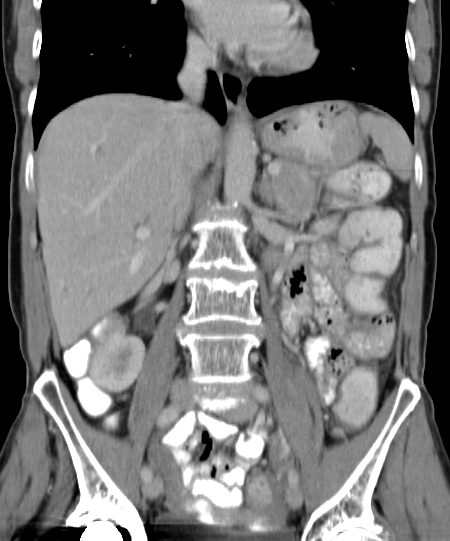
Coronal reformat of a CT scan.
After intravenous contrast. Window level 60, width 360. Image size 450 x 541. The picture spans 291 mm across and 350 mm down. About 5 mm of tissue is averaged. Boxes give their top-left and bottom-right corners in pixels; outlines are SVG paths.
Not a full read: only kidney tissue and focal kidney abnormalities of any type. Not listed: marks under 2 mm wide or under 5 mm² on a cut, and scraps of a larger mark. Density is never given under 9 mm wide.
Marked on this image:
Right kidney tissue: outline M113 329H120L126 336L138 337L142 340L145 347L143 366L139 375L133 385L121 394L113 393L100 385L92 371L93 359L96 352V348L100 342L99 340L103 335Z. The left kidney is not seen on this cut.
No focal abnormality is marked in the right kidney on this image.